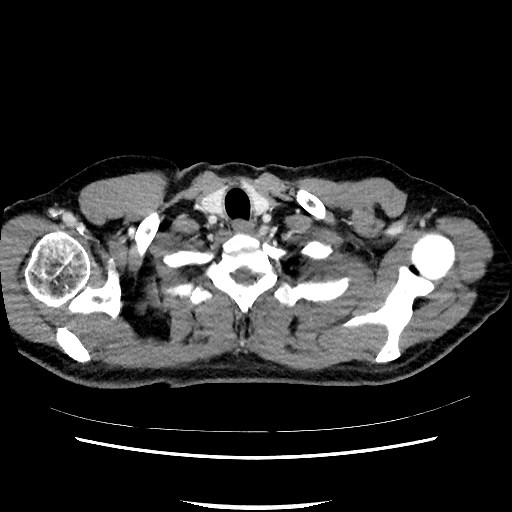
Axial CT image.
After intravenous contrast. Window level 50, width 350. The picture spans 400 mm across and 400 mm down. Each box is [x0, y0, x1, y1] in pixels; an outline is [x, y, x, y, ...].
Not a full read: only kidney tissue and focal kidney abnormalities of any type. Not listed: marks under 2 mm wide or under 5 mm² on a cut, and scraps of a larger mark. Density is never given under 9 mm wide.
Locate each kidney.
This slice is about 27 cm above the level of the kidneys and shows no kidney.
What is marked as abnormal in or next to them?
None.